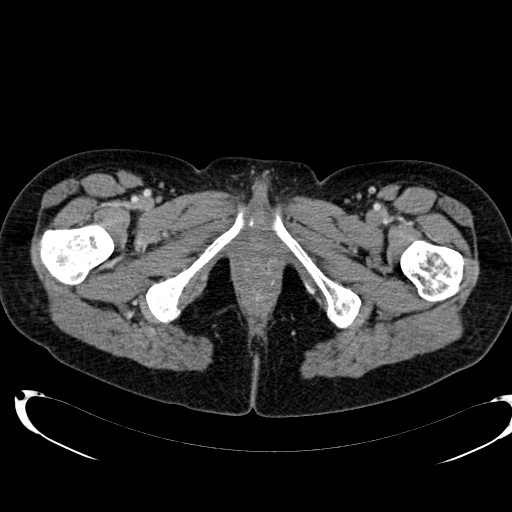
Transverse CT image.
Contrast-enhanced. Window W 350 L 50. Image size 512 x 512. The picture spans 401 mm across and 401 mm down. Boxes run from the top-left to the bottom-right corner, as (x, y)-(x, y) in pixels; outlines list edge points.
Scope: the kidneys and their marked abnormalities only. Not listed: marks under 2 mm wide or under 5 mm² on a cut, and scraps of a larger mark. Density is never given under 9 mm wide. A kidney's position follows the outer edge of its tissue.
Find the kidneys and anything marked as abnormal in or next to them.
The slice lies below the level of the kidneys, by about 18 cm; no kidney tissue is cut.